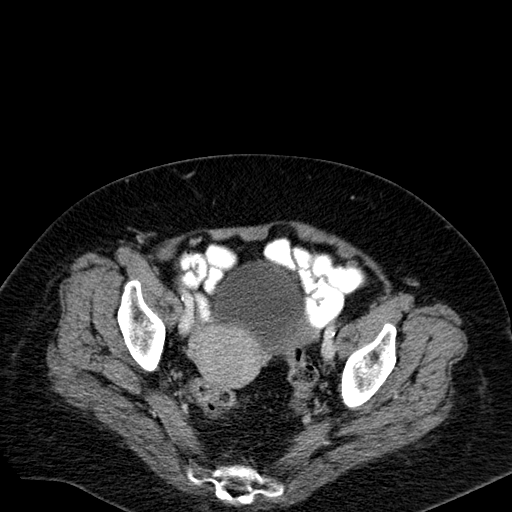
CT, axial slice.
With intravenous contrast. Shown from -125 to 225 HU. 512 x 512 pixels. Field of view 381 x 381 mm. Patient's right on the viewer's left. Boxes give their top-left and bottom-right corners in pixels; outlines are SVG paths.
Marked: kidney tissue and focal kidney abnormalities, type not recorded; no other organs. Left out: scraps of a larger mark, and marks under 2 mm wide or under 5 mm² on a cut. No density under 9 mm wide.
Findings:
The slice lies below the level of the kidneys, by roughly 12 cm; no kidney tissue is cut.